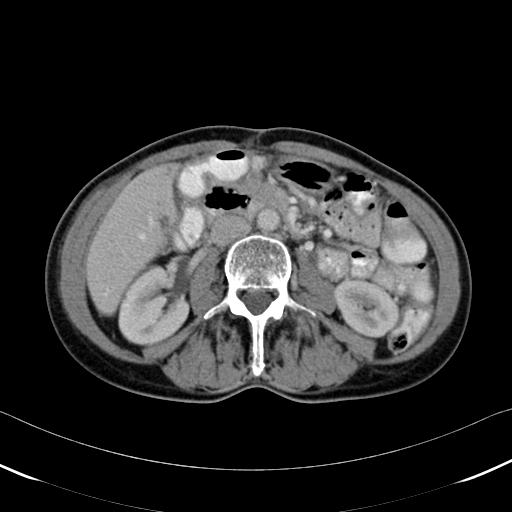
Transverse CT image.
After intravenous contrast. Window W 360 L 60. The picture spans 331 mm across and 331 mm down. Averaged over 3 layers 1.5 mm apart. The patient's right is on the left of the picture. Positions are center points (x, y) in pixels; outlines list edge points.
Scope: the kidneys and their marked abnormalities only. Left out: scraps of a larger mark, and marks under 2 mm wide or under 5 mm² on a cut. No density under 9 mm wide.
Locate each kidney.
Right kidney tissue: outline (153, 266) (161, 266) (162, 268) (164, 268) (167, 272) (168, 277) (168, 284) (166, 286) (163, 286) (156, 294) (166, 297) (166, 305) (164, 306) (164, 309) (162, 310) (165, 312) (172, 303) (174, 303) (181, 295) (184, 295) (184, 298) (186, 299) (187, 304) (189, 305) (189, 312) (187, 313) (187, 317) (183, 325) (180, 326) (172, 336) (160, 340) (159, 342) (133, 343) (130, 342) (122, 334) (121, 329) (119, 328) (119, 311) (121, 310) (122, 302) (126, 298) (125, 294) (127, 293) (128, 288) (135, 282) (136, 278) (139, 275) (143, 274) (145, 271) (152, 268), at the level of its middle third. Left kidney tissue: outline (346, 280) (349, 282) (350, 280) (365, 280) (366, 282) (373, 283) (374, 285) (377, 285) (380, 288) (385, 289) (393, 297) (394, 301) (398, 303) (398, 322) (393, 327) (393, 329) (390, 330) (390, 333) (386, 334) (384, 337) (380, 337) (379, 339) (371, 339) (370, 337) (365, 337) (361, 334) (356, 333) (349, 326) (346, 325) (345, 321) (343, 320) (342, 313) (337, 308) (337, 286) (340, 283) (345, 282), cut through its lower third.
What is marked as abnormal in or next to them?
No focal abnormality is marked in the left kidney on this image.